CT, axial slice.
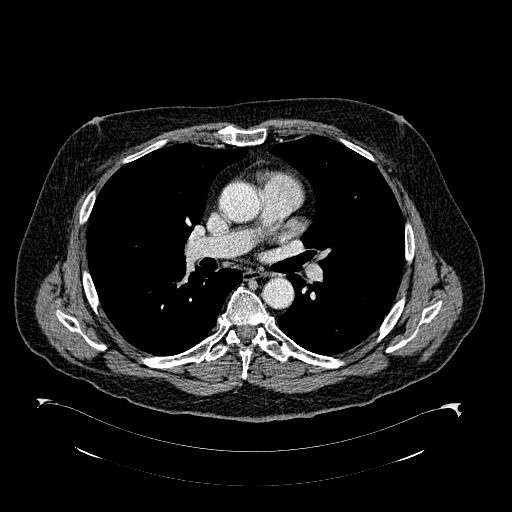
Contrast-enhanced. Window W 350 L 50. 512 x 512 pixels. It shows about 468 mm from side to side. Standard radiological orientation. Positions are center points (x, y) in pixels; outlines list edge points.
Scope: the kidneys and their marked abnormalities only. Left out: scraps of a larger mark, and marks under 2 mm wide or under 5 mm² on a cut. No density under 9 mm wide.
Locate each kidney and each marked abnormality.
No kidney is on this slice, which lies roughly 14 cm above the level of the kidneys.